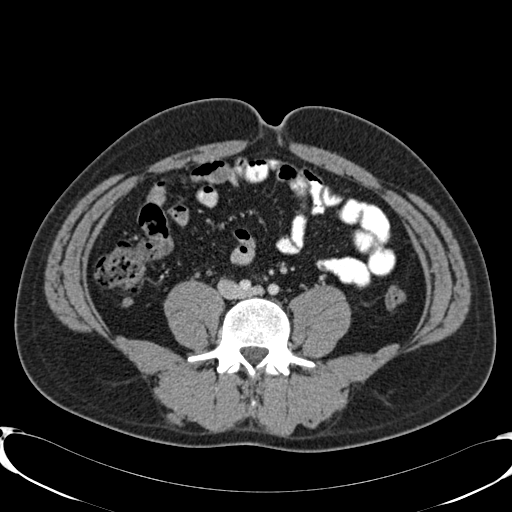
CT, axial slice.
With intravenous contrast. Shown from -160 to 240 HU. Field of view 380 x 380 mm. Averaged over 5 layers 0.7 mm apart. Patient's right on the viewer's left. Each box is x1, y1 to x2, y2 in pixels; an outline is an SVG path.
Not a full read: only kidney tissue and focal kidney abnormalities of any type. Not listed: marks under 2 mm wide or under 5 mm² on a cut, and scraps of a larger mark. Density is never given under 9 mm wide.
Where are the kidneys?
The slice lies below the level of the kidneys, by about 6 cm; no kidney tissue is cut.
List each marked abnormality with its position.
None.